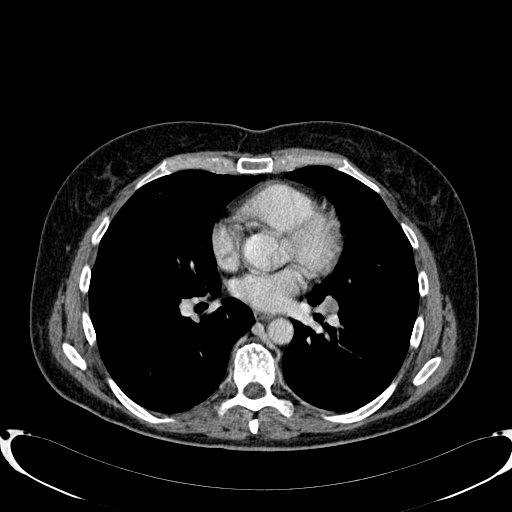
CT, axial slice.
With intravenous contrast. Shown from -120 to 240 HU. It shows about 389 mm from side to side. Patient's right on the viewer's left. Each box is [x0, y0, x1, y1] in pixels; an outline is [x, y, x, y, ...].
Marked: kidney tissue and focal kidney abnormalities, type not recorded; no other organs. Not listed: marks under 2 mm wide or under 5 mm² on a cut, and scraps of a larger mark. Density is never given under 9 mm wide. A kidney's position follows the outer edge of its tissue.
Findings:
No kidney is on this slice, which lies about 11 cm above the level of the kidneys.